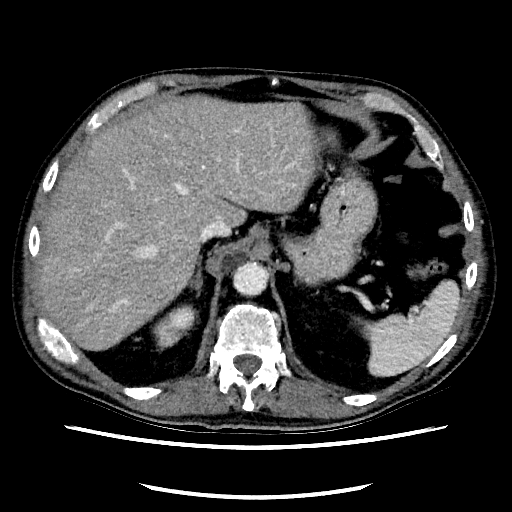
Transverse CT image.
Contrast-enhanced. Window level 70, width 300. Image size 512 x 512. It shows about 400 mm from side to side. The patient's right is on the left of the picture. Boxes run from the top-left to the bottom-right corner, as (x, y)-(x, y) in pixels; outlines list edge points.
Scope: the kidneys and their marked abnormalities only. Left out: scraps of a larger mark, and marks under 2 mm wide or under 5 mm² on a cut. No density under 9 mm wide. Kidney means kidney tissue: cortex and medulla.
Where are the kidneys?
The right renal parenchyma is at (150, 304)-(198, 349); the slice crosses its upper third. This cut lies at the very end of the left kidney.
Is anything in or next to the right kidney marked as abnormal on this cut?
No. No lesion is recorded in the right kidney on this cut.
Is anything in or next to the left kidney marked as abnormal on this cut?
No.